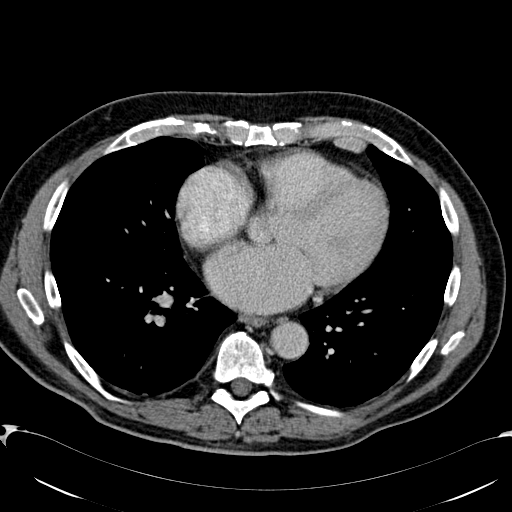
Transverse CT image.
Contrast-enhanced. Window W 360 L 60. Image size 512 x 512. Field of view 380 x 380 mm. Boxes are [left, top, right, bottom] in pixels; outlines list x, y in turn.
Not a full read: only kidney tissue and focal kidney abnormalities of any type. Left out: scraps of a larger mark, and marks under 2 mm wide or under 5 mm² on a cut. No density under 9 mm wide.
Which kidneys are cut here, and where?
This slice is about 11 cm above the level of the kidney and shows no kidney.
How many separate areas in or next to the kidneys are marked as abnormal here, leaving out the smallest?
None.